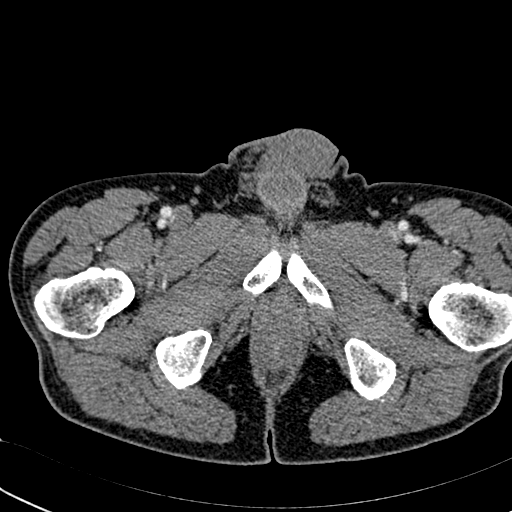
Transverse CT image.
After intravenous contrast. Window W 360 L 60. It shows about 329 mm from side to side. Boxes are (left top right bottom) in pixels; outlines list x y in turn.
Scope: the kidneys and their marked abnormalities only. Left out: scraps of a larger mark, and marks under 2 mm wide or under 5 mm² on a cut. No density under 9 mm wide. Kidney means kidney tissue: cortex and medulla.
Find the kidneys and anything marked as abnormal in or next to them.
No kidney is on this slice, which lies about 22 cm below the level of the kidney.